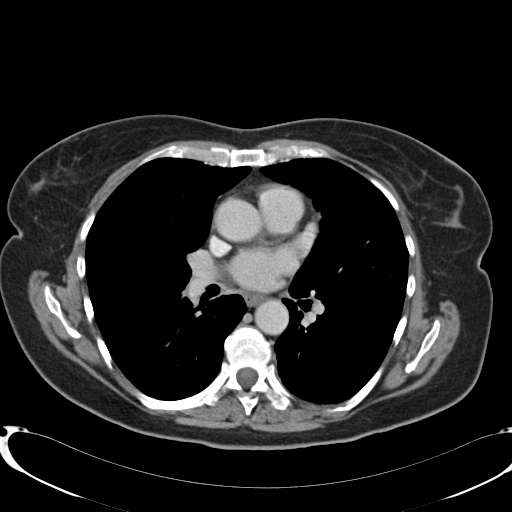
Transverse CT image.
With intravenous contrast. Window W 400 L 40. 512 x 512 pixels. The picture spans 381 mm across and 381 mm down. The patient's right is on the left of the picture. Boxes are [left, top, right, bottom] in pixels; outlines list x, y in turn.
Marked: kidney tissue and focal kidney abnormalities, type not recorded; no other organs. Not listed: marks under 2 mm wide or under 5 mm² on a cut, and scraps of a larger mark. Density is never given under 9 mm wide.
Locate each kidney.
No kidney is on this slice, which lies roughly 13 cm above the level of the kidneys.
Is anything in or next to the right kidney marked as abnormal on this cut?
No.
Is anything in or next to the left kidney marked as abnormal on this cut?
No.